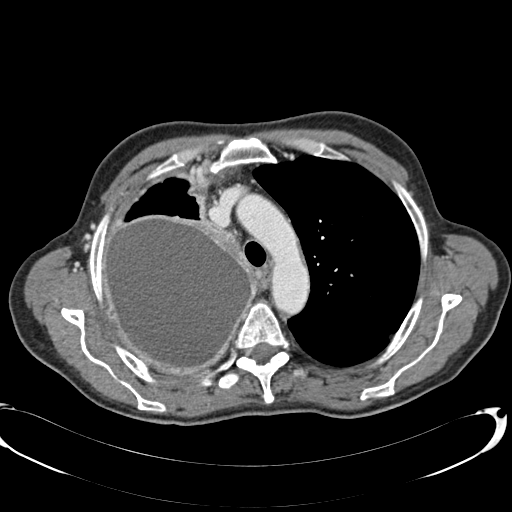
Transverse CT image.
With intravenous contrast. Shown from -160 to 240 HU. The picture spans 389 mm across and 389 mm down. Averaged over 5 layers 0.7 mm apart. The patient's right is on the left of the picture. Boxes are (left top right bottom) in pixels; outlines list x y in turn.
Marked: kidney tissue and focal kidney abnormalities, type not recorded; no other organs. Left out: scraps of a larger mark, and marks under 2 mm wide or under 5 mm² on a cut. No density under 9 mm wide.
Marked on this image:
This slice is about 21 cm above the level of the kidney and shows no kidney.